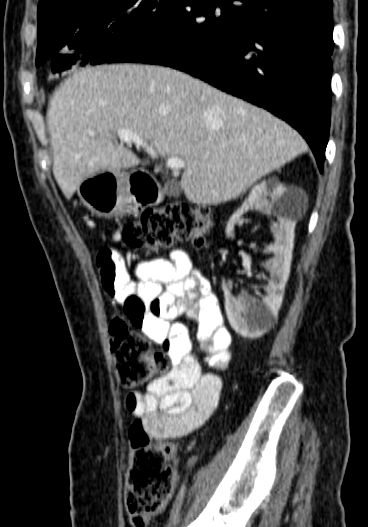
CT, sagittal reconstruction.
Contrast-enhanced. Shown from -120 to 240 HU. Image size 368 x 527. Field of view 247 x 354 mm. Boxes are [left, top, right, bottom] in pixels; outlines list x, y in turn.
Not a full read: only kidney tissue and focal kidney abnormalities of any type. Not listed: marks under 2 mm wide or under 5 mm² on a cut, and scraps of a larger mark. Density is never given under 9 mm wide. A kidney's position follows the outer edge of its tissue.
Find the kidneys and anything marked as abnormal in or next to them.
Right kidney tissue: in three parts, outline [224, 283, 233, 297, 256, 297, 257, 301, 248, 310, 247, 324, 252, 331, 265, 330, 266, 331, 264, 335, 258, 339, 246, 339, 232, 326, 229, 322, 228, 314, 226, 311, 225, 296, 223, 293], outline [262, 181, 267, 182, 266, 188, 270, 194, 280, 182, 288, 184, 286, 192, 272, 205, 271, 211, 276, 216, 271, 217, 267, 214, 262, 214, 260, 212, 248, 212, 241, 218, 241, 220, 238, 223, 234, 225, 233, 238, 230, 239, 228, 223, 231, 216, 235, 210, 238, 210, 242, 206, 246, 198, 257, 186, 257, 184] and outline [279, 216, 298, 222, 295, 227, 295, 241, 291, 271, 285, 287, 283, 299, 281, 301, 277, 324, 274, 324, 273, 316, 266, 308, 264, 303, 261, 301, 261, 297, 262, 295, 267, 293, 268, 259, 275, 232, 279, 224].
2.2 x 2.0 cm abnormality of the right kidney, lower pole, at [245, 298, 276, 332]; mean about 20 HU, darker than the nearby kidney tissue (about 100 HU). Abnormality of the right kidney, upper pole, 1.3 x 0.8 cm, at [265, 175, 280, 195]. The right kidney has an abnormality of 2.7 x 2.5 cm, posterior upper pole, at [270, 184, 310, 222]; average density 5 HU, close to water in density. 0.6 x 0.5 cm abnormality of the right kidney, at [270, 274, 280, 285]. Right renal abnormality, at [274, 289, 281, 296]; smaller than 5 mm in this plane.